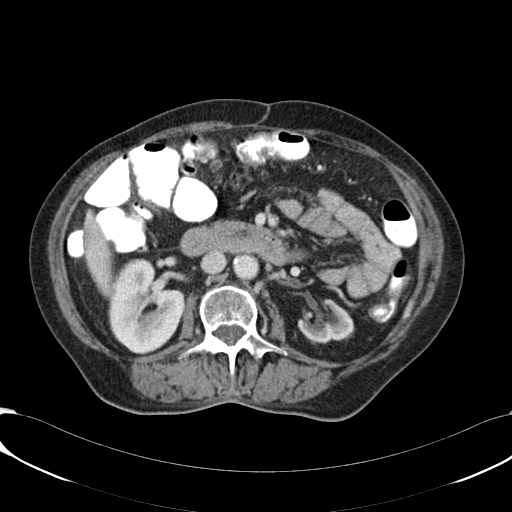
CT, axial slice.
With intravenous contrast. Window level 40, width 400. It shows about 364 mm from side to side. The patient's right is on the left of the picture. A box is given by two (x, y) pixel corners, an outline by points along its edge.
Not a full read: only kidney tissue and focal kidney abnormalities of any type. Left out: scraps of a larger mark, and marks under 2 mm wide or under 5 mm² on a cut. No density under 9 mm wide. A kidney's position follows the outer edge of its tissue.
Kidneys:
Right kidney tissue: outline (137, 261) (147, 262) (154, 269) (153, 283) (150, 286) (147, 292) (150, 298) (153, 294) (162, 293) (163, 291) (179, 290) (180, 292) (178, 292) (183, 294) (185, 301) (183, 313) (181, 315) (180, 322) (177, 325) (176, 331) (169, 338) (166, 344) (158, 347) (154, 351) (147, 353) (135, 353) (122, 344) (118, 340) (113, 331) (113, 325) (110, 324) (112, 322) (110, 319) (112, 318) (113, 299) (115, 297) (118, 276) (126, 266). Left kidney tissue: outline (327, 300) (334, 301) (333, 302) (353, 320) (353, 332) (352, 331) (346, 339) (342, 340) (333, 339) (329, 342) (316, 342) (314, 340) (310, 340) (303, 334) (303, 332) (299, 328) (299, 320) (301, 319) (302, 321) (307, 323) (310, 322) (311, 324) (321, 324) (322, 322) (330, 322) (331, 321) (329, 320) (329, 316) (333, 313) (333, 312) (328, 309) (327, 305) (327, 307) (325, 306) (325, 301), cut through its mid portion.
No lesion is recorded in either kidney on this cut.